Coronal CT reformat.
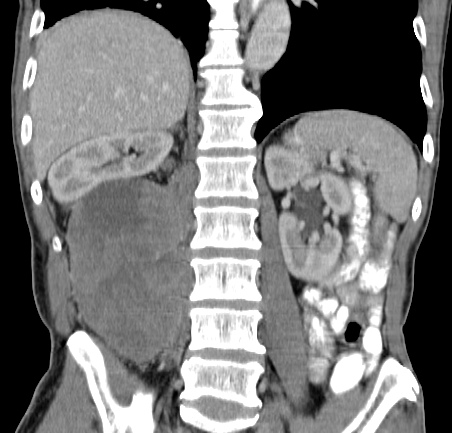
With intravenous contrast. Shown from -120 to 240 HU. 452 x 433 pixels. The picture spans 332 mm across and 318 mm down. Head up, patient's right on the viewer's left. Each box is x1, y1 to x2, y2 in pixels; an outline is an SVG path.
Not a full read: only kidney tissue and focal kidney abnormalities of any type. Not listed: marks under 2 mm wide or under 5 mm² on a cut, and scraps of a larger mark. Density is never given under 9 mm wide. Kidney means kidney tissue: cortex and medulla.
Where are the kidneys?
Right kidney x1=46 y1=127 x2=175 y2=205. Left kidney tissue: in two parts, outline M274 145L295 150L305 159L311 162L318 173L328 172L344 180L348 185L349 192L352 198L351 208L342 216L334 214L323 199L319 179L315 176L302 178L288 189L276 190L269 183L265 167L266 150Z and outline M285 211L291 213L298 220L299 225L301 227V234L308 245H316L320 236L326 234L328 229L337 230L341 234L342 245L337 264L324 276L315 280H302L297 278L288 267L283 255L279 227V219Z.
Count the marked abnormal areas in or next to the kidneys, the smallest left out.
None to list on this cut.
No focal abnormality is recorded in the left kidney on this cut.